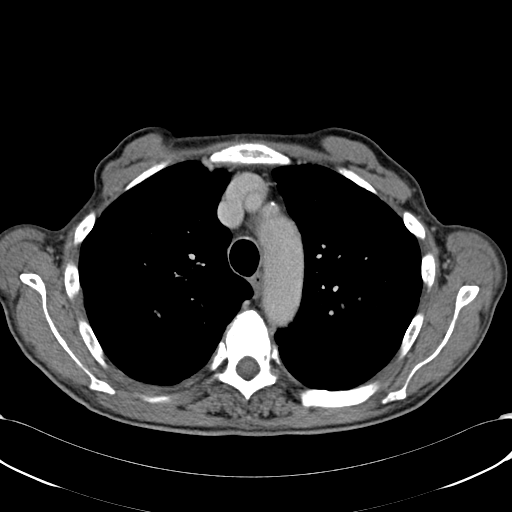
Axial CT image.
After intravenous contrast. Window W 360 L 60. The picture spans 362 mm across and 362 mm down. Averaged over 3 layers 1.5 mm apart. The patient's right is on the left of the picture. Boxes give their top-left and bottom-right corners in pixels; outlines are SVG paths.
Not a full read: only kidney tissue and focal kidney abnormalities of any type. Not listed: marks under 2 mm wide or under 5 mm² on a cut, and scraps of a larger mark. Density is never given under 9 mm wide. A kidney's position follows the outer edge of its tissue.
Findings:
The slice lies above the level of the kidneys, by roughly 21 cm; no kidney tissue is cut.